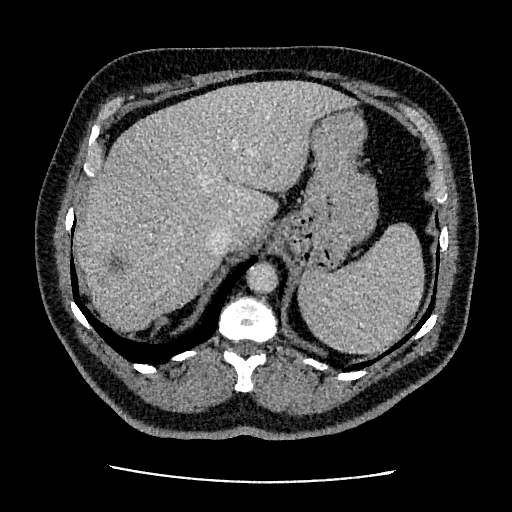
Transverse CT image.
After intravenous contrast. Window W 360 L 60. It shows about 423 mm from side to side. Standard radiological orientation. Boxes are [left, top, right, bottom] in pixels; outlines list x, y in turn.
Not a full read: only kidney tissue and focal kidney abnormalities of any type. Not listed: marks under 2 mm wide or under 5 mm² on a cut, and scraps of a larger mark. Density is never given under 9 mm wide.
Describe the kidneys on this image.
No kidney is on this slice, which lies less than 3 cm above the level of the kidneys.